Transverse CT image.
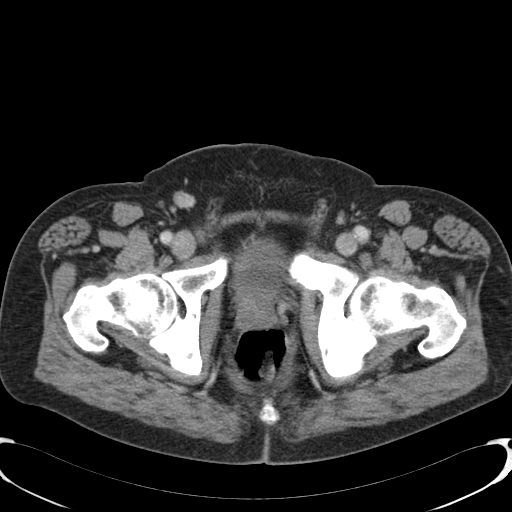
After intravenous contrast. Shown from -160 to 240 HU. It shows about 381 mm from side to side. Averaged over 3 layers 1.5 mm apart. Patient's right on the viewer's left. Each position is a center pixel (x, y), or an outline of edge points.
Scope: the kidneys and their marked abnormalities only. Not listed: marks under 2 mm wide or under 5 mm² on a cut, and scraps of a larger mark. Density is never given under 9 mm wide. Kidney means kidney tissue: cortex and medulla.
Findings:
This slice is roughly 19 cm below the level of the kidneys and shows no kidney.